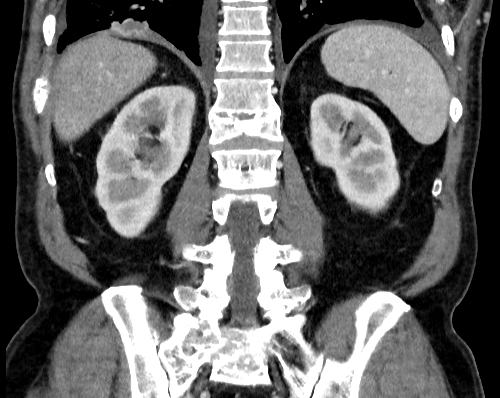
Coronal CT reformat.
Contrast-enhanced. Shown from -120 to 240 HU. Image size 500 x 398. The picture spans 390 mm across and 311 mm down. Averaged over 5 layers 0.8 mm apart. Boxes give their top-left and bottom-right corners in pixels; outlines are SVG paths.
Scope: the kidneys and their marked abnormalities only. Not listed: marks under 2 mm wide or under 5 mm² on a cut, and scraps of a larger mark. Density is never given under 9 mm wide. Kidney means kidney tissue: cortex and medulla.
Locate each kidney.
Right kidney tissue: outline M161 84L182 85L193 92L195 103L188 148L178 170L161 192L156 213L148 225L139 235L133 238H128L119 234L111 226L107 218L106 212L98 199L96 192L98 181L97 157L98 153L101 150L104 138L120 111L141 92L153 86Z. Left kidney tissue: outline M327 92L343 95L354 101H359L366 105L380 118L389 132L393 152L397 162L399 186L397 191L386 206L378 211L362 208L349 202L339 188L338 181L334 171L331 168L321 164L317 161L315 157L311 144V107L313 101L317 97Z.
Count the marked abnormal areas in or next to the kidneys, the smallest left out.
None to list on this cut.
No focal abnormality is recorded in the right kidney on this cut.